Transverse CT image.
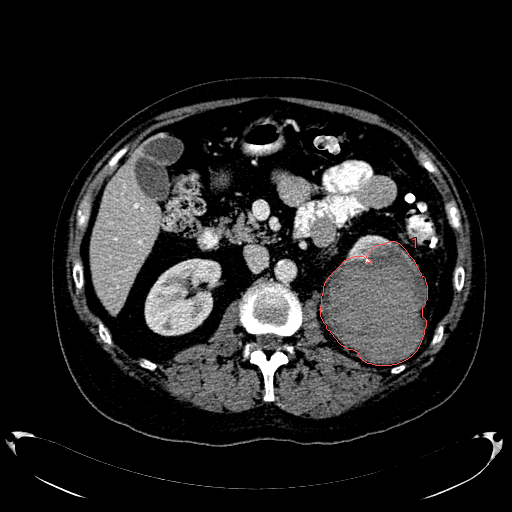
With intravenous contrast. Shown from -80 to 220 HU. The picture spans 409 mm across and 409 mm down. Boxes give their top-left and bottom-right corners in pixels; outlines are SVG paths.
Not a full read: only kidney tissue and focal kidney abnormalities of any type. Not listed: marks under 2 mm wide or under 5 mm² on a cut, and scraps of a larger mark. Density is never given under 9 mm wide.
Right kidney tissue: x1=143 y1=257 x2=224 y2=339, cut through its mid portion. Left kidney tissue: outline M365 236H378L391 241V243L385 246L377 247L373 250L368 256V257L372 260L373 263L372 264H366L364 262L363 258H355L347 261L353 246L360 238Z.
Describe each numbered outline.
1. 9.8 x 8.4 cm abnormality of the left kidney, average density 55 HU, lower than the kidney tissue beside it (about 125 HU).